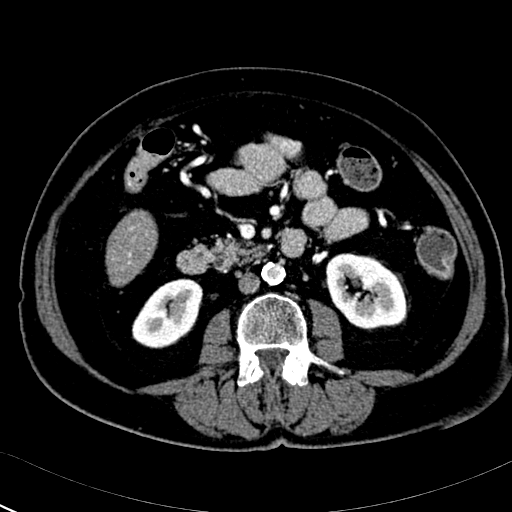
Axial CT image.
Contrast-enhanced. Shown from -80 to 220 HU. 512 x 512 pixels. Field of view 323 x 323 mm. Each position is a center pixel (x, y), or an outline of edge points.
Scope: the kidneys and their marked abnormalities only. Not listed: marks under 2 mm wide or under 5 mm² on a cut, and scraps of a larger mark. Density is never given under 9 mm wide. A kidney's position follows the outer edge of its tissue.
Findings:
Right kidney tissue: outline (177, 279) (192, 280) (201, 289) (202, 288) (202, 298) (199, 301) (199, 308) (194, 323) (177, 340) (168, 344) (152, 346) (139, 341) (134, 335) (134, 325) (137, 318) (143, 311) (148, 301) (160, 288) (163, 287) (166, 283); the slice crosses its lower third. Left kidney tissue: outline (344, 253) (352, 253) (352, 255) (375, 261) (397, 278) (402, 288) (404, 297) (406, 298) (406, 314) (401, 322) (398, 324) (381, 325) (381, 327) (365, 329) (364, 327) (354, 324) (335, 304) (332, 294) (330, 293) (330, 288) (326, 276) (326, 267) (332, 259).
No focal lesion is recorded in either kidney on this cut.